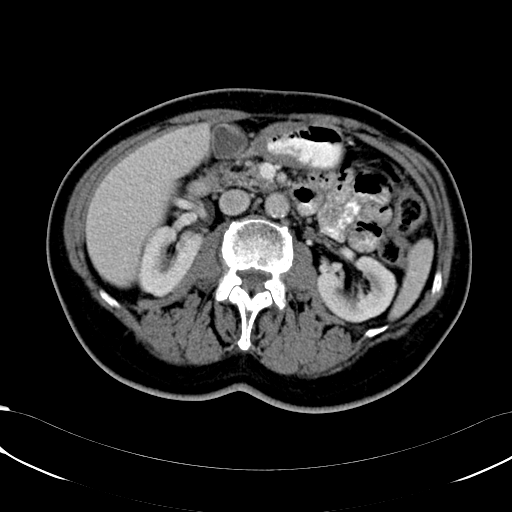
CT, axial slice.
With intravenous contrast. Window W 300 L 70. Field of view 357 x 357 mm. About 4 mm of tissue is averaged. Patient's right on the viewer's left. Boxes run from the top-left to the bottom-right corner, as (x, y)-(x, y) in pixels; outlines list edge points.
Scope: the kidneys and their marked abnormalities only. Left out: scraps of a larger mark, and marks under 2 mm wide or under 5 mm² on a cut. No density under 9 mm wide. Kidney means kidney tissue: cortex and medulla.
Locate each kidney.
Right kidney tissue: outline (163, 225) (172, 228) (172, 230) (176, 234) (175, 240) (171, 244) (169, 244) (168, 247) (165, 249) (166, 264) (178, 253) (178, 244) (181, 240) (182, 235) (185, 232) (192, 231) (196, 234) (201, 234) (202, 242) (199, 246) (198, 252) (196, 253) (195, 260) (192, 263) (191, 268) (189, 269) (189, 273) (184, 278) (181, 284) (177, 285) (171, 293) (162, 296) (154, 296) (156, 295) (148, 293) (141, 287) (141, 282) (139, 281) (139, 268) (141, 267) (143, 251) (145, 250) (149, 238) (152, 236) (153, 232) (156, 229) (162, 227); the slice crosses its upper pole. Left kidney tissue: outline (361, 257) (370, 257) (374, 260) (379, 261) (382, 265) (384, 265) (388, 270) (393, 273) (394, 279) (396, 280) (396, 293) (394, 294) (392, 303) (379, 316) (370, 318) (366, 321) (362, 321) (361, 323) (353, 323) (352, 321) (347, 321) (343, 318) (338, 317) (335, 313) (333, 313) (330, 310) (327, 302) (324, 300) (318, 288) (318, 278) (323, 273) (322, 272) (334, 272) (336, 273) (341, 283) (343, 284) (343, 292) (345, 294) (354, 295) (355, 297) (356, 297) (359, 294) (365, 294) (370, 289) (370, 284) (369, 281) (363, 277) (363, 273) (357, 270) (356, 264).
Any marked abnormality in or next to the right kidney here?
No. No focal lesion is recorded in the right kidney on this cut.
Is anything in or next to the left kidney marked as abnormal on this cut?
None to list on this cut.